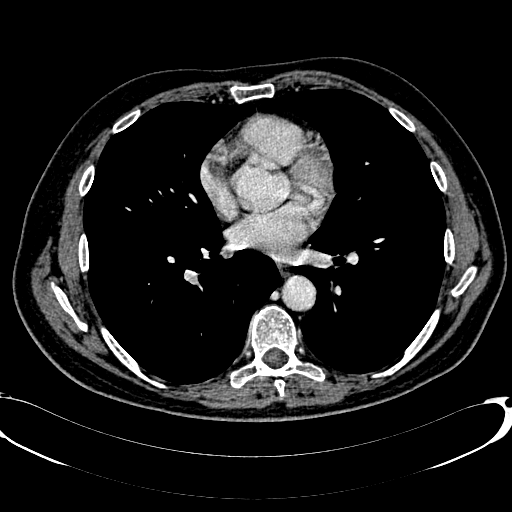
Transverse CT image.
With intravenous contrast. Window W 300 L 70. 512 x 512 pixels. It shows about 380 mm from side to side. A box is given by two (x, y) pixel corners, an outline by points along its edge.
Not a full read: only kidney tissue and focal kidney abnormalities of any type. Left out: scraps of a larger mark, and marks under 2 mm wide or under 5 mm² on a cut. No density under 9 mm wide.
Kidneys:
No kidney is on this slice, which lies roughly 9 cm above the level of the kidneys.